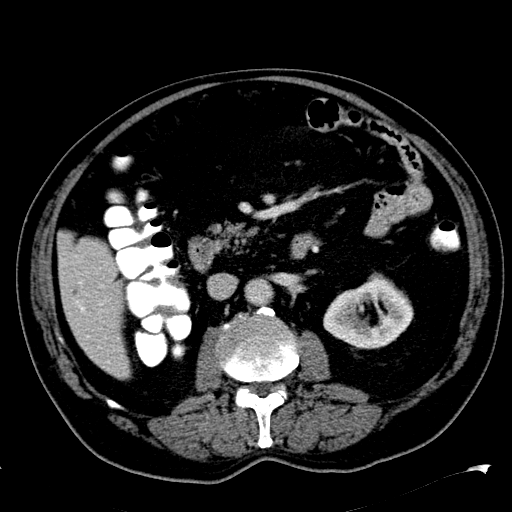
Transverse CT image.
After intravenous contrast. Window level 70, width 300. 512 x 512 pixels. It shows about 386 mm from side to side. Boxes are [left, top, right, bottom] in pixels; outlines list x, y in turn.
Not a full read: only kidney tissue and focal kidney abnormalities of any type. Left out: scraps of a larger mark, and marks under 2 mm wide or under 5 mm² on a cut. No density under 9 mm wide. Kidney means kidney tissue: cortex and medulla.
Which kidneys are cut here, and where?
The right renal fossa holds no kidney. Left kidney tissue: outline [374, 275, 381, 275, 384, 279, 389, 280, 409, 300, 411, 307, 413, 308, 413, 320, 411, 321, 410, 325, 407, 327, 405, 332, 400, 334, 397, 340, 391, 342, 389, 345, 377, 349, 356, 348, 348, 344, 347, 342, 342, 341, 339, 338, 333, 336, 325, 329, 325, 313, 329, 306, 332, 304, 332, 302, 340, 294, 347, 292, 348, 290, 361, 287, 370, 279, 371, 276].
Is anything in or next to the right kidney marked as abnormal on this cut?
No.
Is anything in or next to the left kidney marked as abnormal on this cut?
No. The left kidney shows no marked lesion here.